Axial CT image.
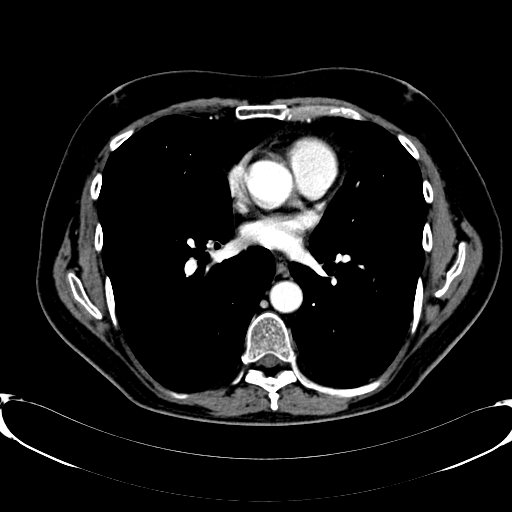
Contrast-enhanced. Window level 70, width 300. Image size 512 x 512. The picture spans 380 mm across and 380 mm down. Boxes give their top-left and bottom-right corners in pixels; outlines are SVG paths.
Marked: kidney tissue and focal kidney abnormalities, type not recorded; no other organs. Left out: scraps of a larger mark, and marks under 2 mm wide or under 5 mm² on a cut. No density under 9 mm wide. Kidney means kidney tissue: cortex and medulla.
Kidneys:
This slice is about 16 cm above the level of the kidneys and shows no kidney.